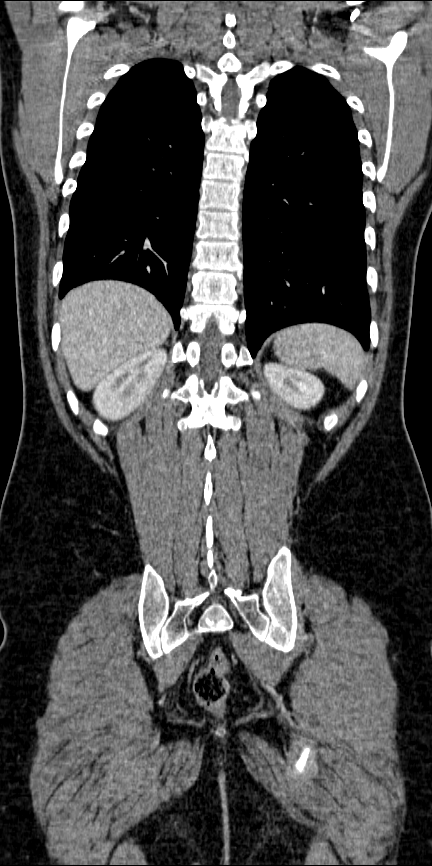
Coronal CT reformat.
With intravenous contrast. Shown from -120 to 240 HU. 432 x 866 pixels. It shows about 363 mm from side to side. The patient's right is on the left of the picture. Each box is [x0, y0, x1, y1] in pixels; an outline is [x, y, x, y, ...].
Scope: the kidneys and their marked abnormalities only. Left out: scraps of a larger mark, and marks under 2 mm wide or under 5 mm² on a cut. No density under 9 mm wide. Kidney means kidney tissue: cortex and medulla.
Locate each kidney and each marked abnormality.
Right kidney tissue: outline [153, 348, 164, 349, 166, 362, 162, 369, 160, 377, 156, 383, 156, 386, 145, 402, 137, 409, 134, 409, 131, 413, 129, 413, 126, 416, 121, 416, 119, 418, 113, 419, 104, 414, 100, 414, 94, 402, 97, 386, 116, 368, 122, 366, 129, 359, 132, 359]. Left kidney tissue: outline [269, 363, 276, 363, 281, 366, 286, 366, 288, 368, 293, 368, 295, 370, 301, 370, 311, 373, 321, 382, 324, 388, 324, 394, 320, 401, 309, 409, 295, 409, 292, 405, 289, 405, 287, 402, 279, 398, 279, 396, 272, 391, 269, 382, 265, 377, 265, 367].
No focal lesion is recorded in either kidney on this cut.